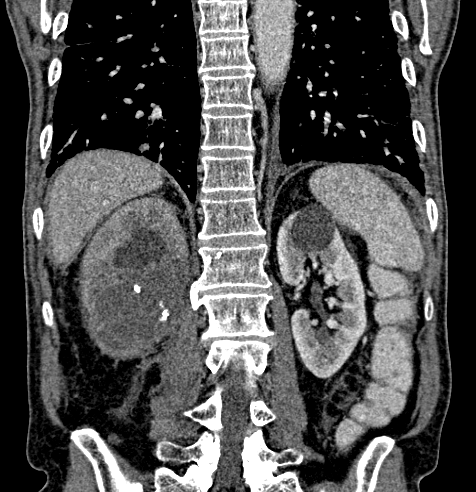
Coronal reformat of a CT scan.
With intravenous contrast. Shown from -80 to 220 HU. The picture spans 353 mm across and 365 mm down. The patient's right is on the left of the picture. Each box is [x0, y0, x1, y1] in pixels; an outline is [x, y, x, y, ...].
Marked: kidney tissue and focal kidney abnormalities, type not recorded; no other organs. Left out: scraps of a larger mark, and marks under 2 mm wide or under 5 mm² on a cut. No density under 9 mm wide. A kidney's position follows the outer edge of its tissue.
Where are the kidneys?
Right kidney tissue: outline [142, 198, 160, 198, 171, 207, 170, 213, 187, 241, 187, 246, 189, 250, 189, 262, 187, 263, 184, 259, 180, 258, 170, 258, 165, 262, 156, 263, 156, 260, 160, 256, 167, 254, 170, 249, 165, 243, 151, 232, 144, 228, 142, 228, 135, 233, 129, 242, 121, 246, 115, 254, 115, 259, 118, 262, 127, 265, 127, 268, 115, 268, 93, 272, 94, 283, 97, 286, 91, 294, 89, 298, 89, 302, 94, 309, 98, 322, 96, 327, 96, 333, 104, 343, 114, 345, 116, 347, 123, 347, 126, 346, 129, 342, 137, 339, 155, 339, 165, 335, 160, 342, 152, 346, 148, 352, 141, 354, 137, 357, 111, 355, 107, 354, 102, 349, 99, 348, 91, 336, 92, 333, 89, 325, 85, 321, 86, 314, 80, 301, 80, 296, 83, 293, 80, 283, 82, 259, 87, 251, 87, 248, 91, 240, 100, 227, 112, 214, 124, 205, 134, 200]. Left kidney tissue: outline [296, 212, 297, 216, 292, 222, 291, 235, 288, 238, 293, 243, 293, 245, 296, 248, 299, 248, 305, 252, 322, 250, 331, 244, 336, 233, 336, 226, 358, 267, 358, 271, 361, 275, 362, 282, 365, 287, 365, 330, 350, 357, 345, 364, 340, 368, 339, 371, 334, 374, 330, 379, 319, 379, 316, 377, 304, 365, 304, 363, 301, 360, 293, 337, 292, 315, 298, 310, 307, 311, 309, 315, 316, 320, 317, 324, 314, 329, 316, 334, 318, 336, 322, 336, 328, 339, 333, 335, 337, 330, 329, 326, 328, 323, 337, 323, 340, 321, 338, 314, 340, 312, 339, 304, 342, 301, 338, 296, 338, 287, 331, 282, 324, 281, 324, 277, 321, 273, 323, 264, 318, 257, 317, 258, 318, 264, 316, 268, 311, 264, 311, 259, 308, 256, 306, 257, 306, 263, 304, 266, 306, 269, 312, 272, 303, 285, 294, 287, 283, 282, 280, 272, 280, 263, 278, 259, 278, 232, 279, 228, 285, 219].
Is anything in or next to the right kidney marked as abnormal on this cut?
Yes. The right kidney has a lesion of 86 mm, outline [170, 257, 184, 258, 188, 263, 189, 269, 189, 273, 185, 281, 183, 303, 180, 309, 182, 319, 175, 328, 175, 330, 170, 331, 168, 334, 161, 336, 157, 339, 136, 340, 124, 347, 115, 347, 103, 343, 96, 334, 96, 325, 98, 321, 94, 310, 89, 303, 90, 294, 97, 286, 94, 284, 93, 271, 102, 271, 113, 268, 146, 267, 149, 263, 164, 262]; mean about 35 HU, with spots above 300 HU.
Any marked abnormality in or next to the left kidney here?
Yes. The left kidney has a lesion of 37 mm, upper pole, outline [308, 204, 318, 204, 325, 207, 328, 210, 335, 224, 336, 234, 331, 245, 325, 249, 303, 252, 298, 248, 293, 247, 292, 243, 288, 239, 291, 234, 291, 223, 294, 217, 297, 215, 298, 211, 301, 208]; attenuation near 10 HU, near water density, lower than the kidney tissue beside it (about 90 HU).